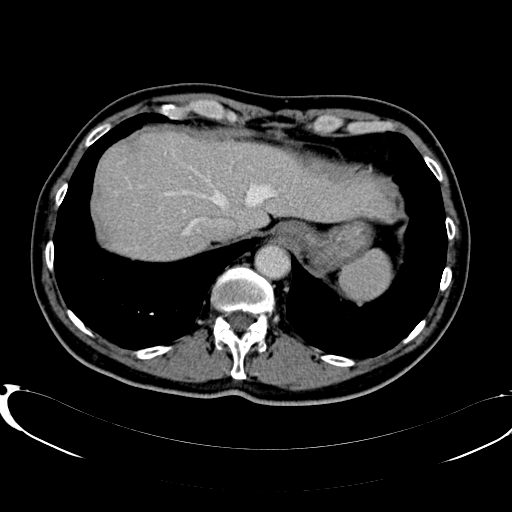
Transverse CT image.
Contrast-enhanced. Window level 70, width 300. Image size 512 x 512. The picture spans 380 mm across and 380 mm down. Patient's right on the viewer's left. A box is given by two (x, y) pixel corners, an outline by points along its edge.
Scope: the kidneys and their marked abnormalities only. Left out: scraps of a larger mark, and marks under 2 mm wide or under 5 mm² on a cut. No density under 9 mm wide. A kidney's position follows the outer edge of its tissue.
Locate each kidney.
This slice is about 7 cm above the level of the kidney and shows no kidney.
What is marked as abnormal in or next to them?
None.